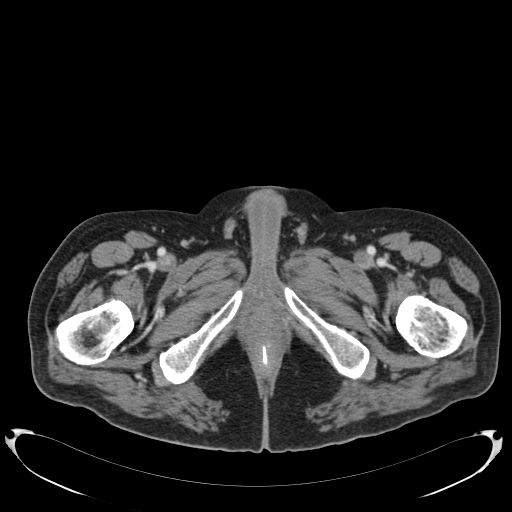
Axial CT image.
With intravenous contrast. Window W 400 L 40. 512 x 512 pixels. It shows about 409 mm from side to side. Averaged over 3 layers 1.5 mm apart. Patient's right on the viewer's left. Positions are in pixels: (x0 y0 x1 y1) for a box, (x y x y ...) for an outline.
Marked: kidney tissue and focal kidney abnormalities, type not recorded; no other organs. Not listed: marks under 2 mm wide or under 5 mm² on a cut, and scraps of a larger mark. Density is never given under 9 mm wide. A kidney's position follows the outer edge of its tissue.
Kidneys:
This slice is about 24 cm below the level of the kidneys and shows no kidney.